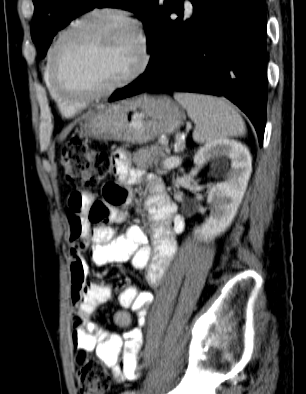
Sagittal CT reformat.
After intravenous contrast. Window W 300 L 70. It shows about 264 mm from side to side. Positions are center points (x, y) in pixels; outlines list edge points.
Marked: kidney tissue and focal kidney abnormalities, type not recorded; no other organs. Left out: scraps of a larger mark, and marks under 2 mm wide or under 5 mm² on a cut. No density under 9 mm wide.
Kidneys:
Left kidney tissue: outline (227, 139) (237, 140) (246, 145) (253, 159) (252, 174) (249, 178) (244, 198) (230, 227) (215, 239) (206, 239) (200, 236) (200, 228) (209, 217) (211, 212) (211, 206) (208, 202) (209, 190) (214, 184) (224, 178) (231, 168) (231, 162) (229, 159) (222, 157) (218, 160) (203, 165) (196, 165) (194, 158) (198, 149) (201, 148) (203, 145) (211, 143) (213, 141) (221, 141).
No focal lesion is recorded in the left kidney on this cut.